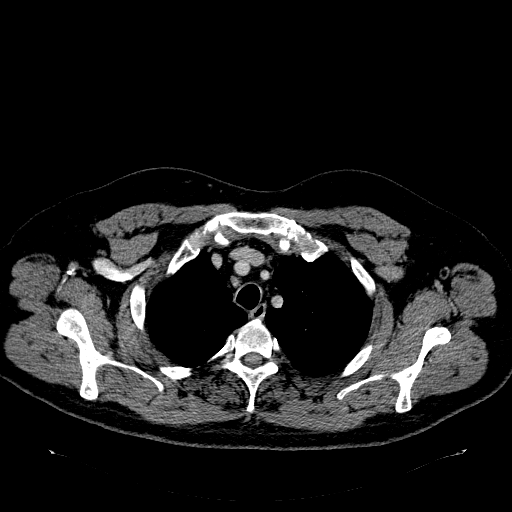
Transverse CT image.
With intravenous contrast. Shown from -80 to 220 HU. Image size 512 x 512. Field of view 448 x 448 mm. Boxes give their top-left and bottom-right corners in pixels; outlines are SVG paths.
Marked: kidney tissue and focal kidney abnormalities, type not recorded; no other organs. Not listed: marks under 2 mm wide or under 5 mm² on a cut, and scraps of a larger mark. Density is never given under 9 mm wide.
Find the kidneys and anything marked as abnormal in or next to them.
The slice lies above the level of the kidneys, by about 25 cm; no kidney tissue is cut.